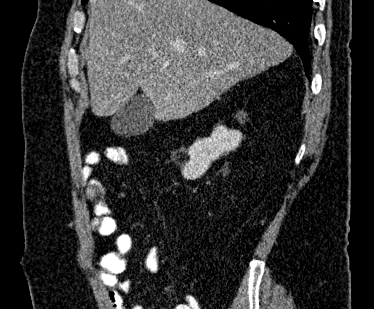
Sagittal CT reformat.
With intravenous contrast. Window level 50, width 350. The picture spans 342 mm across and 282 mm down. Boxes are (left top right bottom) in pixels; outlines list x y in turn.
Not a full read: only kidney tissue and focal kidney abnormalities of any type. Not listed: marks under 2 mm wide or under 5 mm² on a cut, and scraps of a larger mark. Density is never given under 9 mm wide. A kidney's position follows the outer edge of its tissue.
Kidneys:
Right kidney tissue: (180 124 245 182).
No focal abnormality is marked in the right kidney on this image.